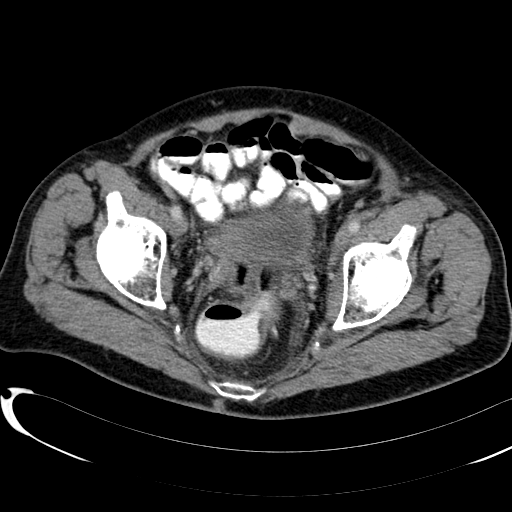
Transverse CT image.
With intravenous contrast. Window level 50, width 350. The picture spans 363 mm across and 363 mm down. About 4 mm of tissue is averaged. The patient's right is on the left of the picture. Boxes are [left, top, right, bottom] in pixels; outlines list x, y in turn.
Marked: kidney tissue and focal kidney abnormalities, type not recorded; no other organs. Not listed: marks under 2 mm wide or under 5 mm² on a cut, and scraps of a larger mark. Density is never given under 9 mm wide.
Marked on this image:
The slice lies below the level of the kidneys, by roughly 10 cm; no kidney tissue is cut.